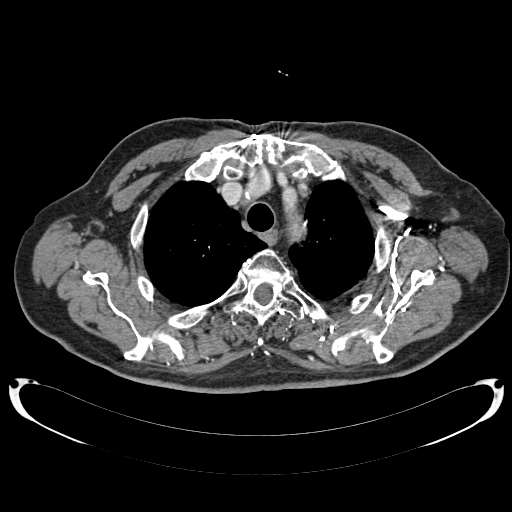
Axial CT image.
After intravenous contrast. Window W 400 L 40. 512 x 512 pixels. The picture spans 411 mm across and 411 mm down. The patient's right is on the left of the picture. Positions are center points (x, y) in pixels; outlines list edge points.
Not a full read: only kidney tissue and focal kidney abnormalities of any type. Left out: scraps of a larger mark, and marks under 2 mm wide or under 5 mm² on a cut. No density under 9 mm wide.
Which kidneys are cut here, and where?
No kidney is on this slice, which lies about 23 cm above the level of the kidneys.
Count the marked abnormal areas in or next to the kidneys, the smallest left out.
None.